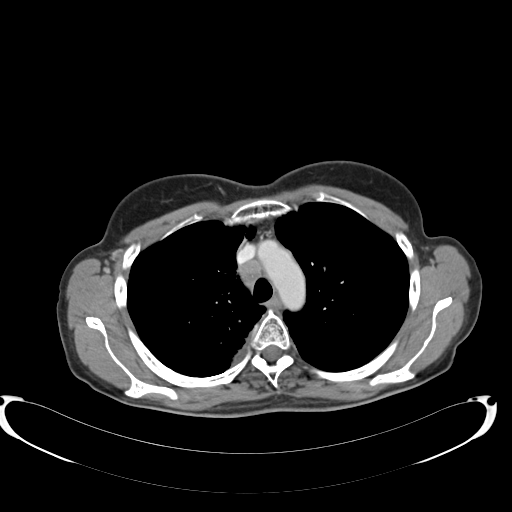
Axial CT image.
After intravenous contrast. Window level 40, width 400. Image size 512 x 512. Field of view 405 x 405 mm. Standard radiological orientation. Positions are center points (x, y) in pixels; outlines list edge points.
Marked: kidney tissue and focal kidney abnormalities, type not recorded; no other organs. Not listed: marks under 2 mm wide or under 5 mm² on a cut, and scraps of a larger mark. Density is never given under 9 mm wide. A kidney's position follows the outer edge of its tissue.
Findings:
This slice is roughly 20 cm above the level of the kidney and shows no kidney.